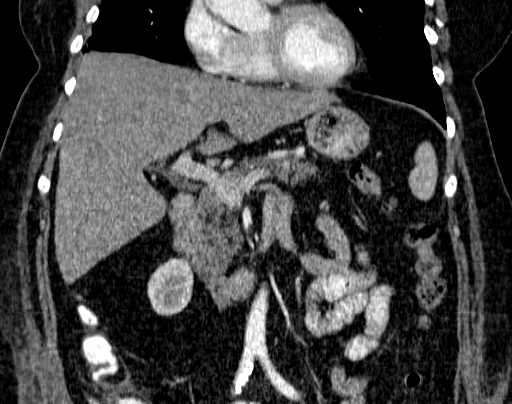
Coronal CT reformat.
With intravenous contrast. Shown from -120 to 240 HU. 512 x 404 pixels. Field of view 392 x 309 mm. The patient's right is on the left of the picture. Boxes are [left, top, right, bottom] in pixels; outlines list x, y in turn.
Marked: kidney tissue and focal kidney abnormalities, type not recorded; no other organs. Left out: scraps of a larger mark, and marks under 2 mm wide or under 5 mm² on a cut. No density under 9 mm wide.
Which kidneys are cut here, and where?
The right renal parenchyma is at [145, 257, 195, 319]. No left kidney on this image.
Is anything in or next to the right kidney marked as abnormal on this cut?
No. No focal abnormality is marked in the right kidney on this image.
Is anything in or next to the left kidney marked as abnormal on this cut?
No.